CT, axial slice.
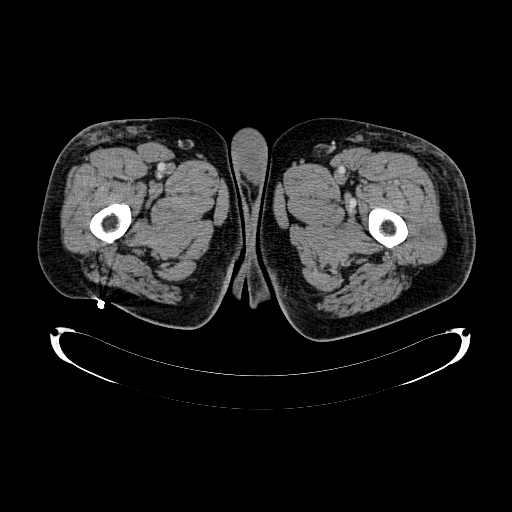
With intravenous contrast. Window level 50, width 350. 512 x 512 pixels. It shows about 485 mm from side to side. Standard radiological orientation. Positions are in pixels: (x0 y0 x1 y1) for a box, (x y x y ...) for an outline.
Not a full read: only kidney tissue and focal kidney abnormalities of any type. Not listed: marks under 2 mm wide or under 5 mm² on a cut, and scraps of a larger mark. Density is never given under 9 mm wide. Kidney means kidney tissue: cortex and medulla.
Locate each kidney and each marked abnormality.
The slice lies below the level of the kidneys, by roughly 26 cm; no kidney tissue is cut.